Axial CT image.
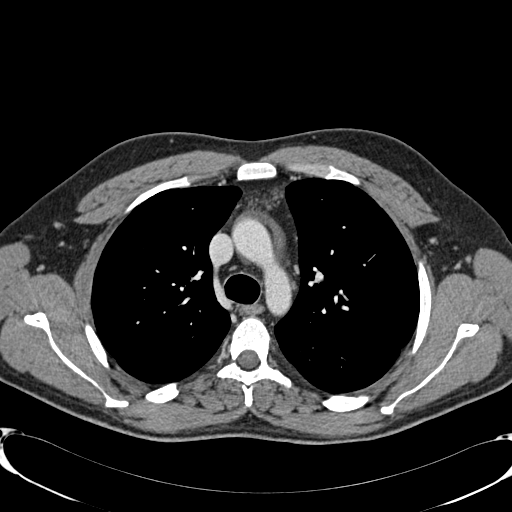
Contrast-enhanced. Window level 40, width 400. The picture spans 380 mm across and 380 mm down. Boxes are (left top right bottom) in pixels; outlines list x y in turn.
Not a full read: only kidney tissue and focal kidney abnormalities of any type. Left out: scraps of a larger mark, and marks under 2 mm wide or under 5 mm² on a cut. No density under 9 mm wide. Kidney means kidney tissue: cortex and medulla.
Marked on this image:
The slice lies above the level of the kidneys, by roughly 17 cm; no kidney tissue is cut.